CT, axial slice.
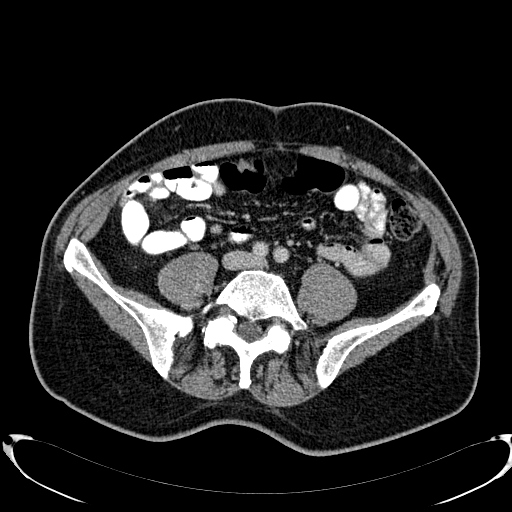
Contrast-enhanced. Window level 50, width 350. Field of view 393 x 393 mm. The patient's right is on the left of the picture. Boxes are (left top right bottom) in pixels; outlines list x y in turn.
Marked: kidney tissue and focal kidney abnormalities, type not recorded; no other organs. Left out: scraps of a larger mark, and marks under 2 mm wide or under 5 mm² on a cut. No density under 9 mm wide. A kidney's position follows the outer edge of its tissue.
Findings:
This slice is about 3 cm below the level of the kidneys and shows no kidney.